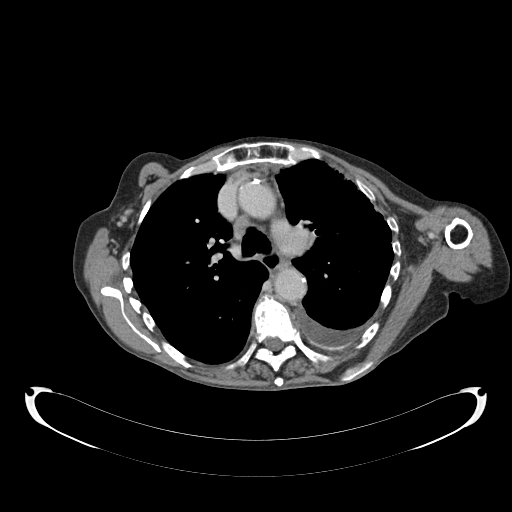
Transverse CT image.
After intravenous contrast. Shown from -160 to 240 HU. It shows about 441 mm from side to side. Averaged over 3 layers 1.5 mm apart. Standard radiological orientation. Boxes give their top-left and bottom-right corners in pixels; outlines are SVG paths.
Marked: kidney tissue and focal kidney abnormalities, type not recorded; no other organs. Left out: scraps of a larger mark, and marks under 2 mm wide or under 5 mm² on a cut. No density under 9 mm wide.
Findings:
This slice is about 14 cm above the level of the kidneys and shows no kidney.